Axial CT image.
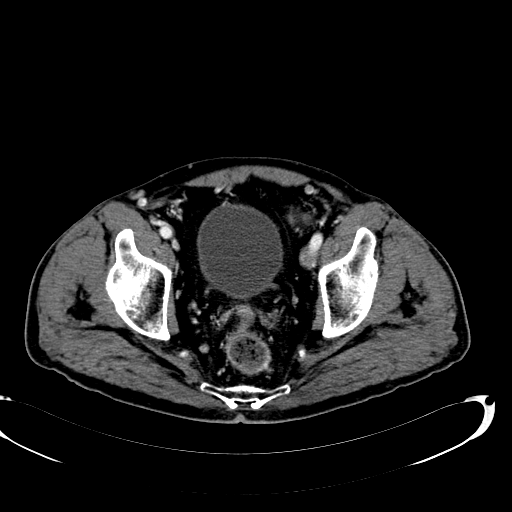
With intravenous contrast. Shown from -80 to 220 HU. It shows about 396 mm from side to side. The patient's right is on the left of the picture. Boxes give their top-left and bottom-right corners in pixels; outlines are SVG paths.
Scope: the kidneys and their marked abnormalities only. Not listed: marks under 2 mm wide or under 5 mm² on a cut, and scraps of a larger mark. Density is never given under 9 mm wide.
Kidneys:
This slice is roughly 13 cm below the level of the kidney and shows no kidney.